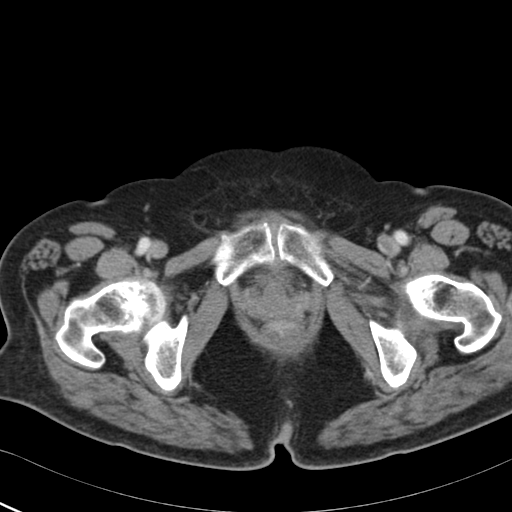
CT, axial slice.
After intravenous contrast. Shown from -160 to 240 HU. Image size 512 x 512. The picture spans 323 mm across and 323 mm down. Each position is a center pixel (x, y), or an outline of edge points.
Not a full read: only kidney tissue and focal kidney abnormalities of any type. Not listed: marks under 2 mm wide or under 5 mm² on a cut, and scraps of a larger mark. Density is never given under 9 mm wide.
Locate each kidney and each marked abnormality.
No kidney is on this slice, which lies roughly 18 cm below the level of the kidneys.